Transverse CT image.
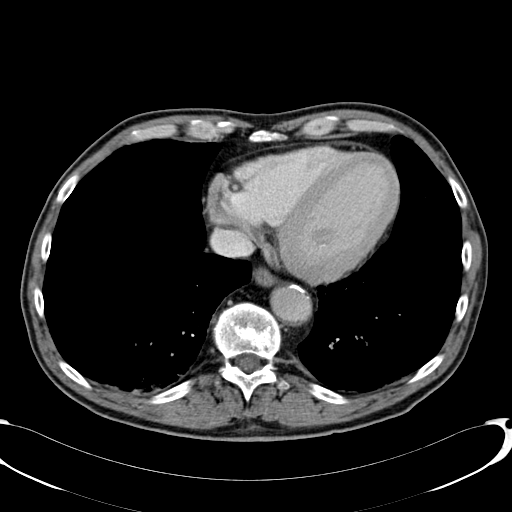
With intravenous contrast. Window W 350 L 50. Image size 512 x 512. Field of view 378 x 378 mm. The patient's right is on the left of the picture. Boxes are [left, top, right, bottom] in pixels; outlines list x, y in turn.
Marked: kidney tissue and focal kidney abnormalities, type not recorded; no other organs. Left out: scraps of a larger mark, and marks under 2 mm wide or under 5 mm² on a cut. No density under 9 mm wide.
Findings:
No kidney is on this slice, which lies about 7 cm above the level of the kidneys.